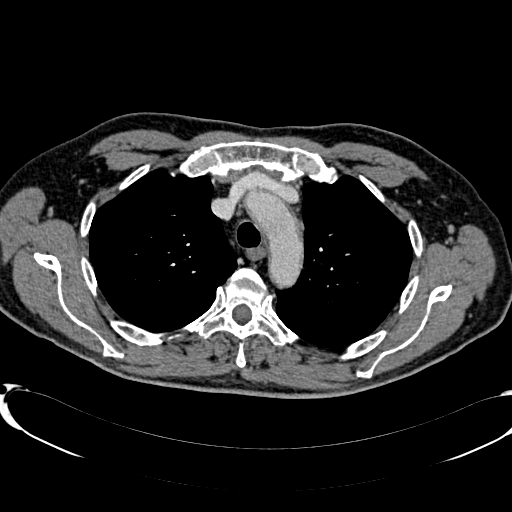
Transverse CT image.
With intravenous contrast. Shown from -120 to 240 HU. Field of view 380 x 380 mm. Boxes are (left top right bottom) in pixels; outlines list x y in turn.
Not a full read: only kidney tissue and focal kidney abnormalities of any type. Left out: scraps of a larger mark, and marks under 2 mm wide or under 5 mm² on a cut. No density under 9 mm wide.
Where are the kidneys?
The slice lies above the level of the kidney, by about 25 cm; no kidney tissue is cut.
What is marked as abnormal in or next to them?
None.